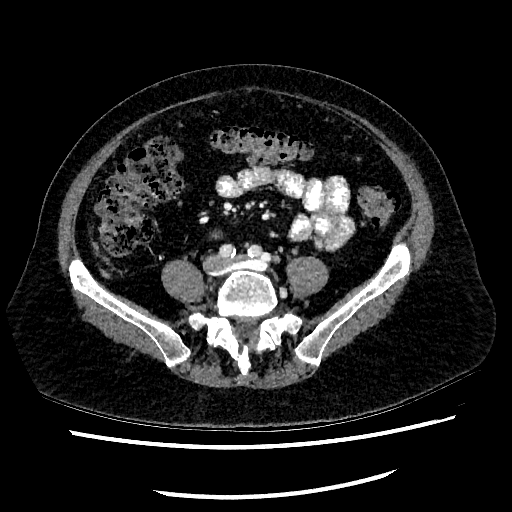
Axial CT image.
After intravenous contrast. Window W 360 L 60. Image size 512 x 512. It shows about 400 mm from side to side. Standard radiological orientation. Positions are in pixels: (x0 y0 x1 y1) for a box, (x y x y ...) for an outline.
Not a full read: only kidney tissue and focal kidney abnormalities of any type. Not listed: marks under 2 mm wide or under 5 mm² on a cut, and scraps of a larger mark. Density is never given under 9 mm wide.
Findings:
This slice is less than 3 cm below the level of the kidneys and shows no kidney.